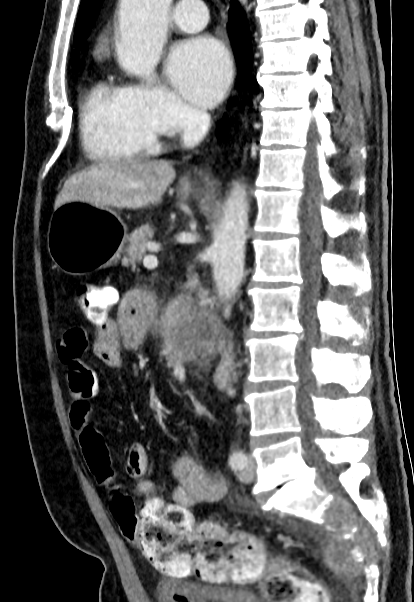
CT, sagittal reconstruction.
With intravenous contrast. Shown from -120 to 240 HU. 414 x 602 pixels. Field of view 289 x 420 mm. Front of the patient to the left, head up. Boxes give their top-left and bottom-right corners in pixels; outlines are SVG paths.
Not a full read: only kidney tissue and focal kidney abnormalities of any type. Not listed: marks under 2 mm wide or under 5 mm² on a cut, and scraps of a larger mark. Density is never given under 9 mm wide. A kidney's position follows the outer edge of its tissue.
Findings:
On the left, this cut meets only the lesion; it joins the kidney tissue on other slices.
| Finding and side | Description | Size on this cut | Attenuation | Position |
|---|---|---|---|---|
| lesion, left kidney | - | 44 x 40 mm | attenuation near 60 HU | outline M183 299L195 300L210 315L214 317L213 320L216 324L215 333L210 343L194 361H183L174 355L167 343L166 338L159 334L161 331L159 329L160 324L165 321V318Z |